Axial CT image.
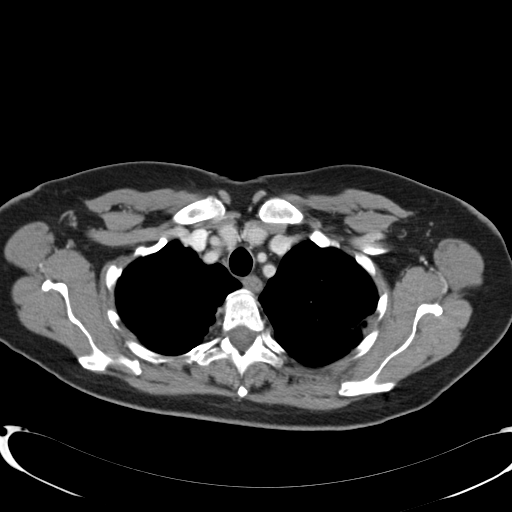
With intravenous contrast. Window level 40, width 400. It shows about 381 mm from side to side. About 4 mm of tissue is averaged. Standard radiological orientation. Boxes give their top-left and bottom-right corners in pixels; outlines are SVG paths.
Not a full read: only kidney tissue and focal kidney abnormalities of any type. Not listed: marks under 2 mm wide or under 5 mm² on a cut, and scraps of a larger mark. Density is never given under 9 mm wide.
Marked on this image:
This slice is about 22 cm above the level of the kidneys and shows no kidney.